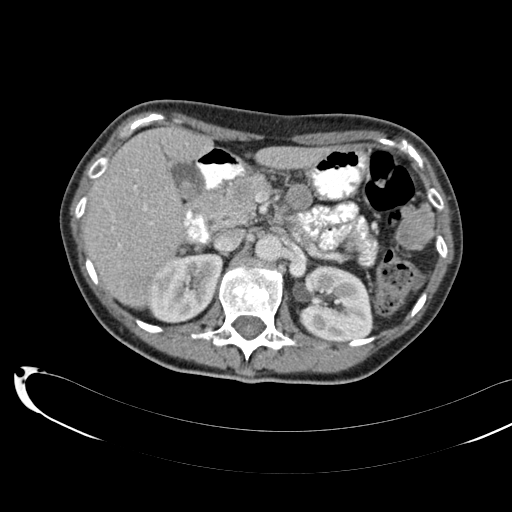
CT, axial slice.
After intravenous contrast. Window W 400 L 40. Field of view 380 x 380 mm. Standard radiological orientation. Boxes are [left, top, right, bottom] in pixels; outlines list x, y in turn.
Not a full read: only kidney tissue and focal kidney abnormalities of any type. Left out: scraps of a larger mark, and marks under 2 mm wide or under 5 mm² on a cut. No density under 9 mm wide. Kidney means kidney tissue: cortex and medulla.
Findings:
Right kidney [146, 253, 224, 324], at the level of its upper third. Left kidney tissue: [298, 265, 375, 343].
| Finding | Site and notes | Size | Density | Location |
|---|---|---|---|---|
| focal abnormality, right kidney | seen only at its margin on this cut | - | - | [153, 277, 171, 291] |
No focal abnormality is recorded in the left kidney on this cut.